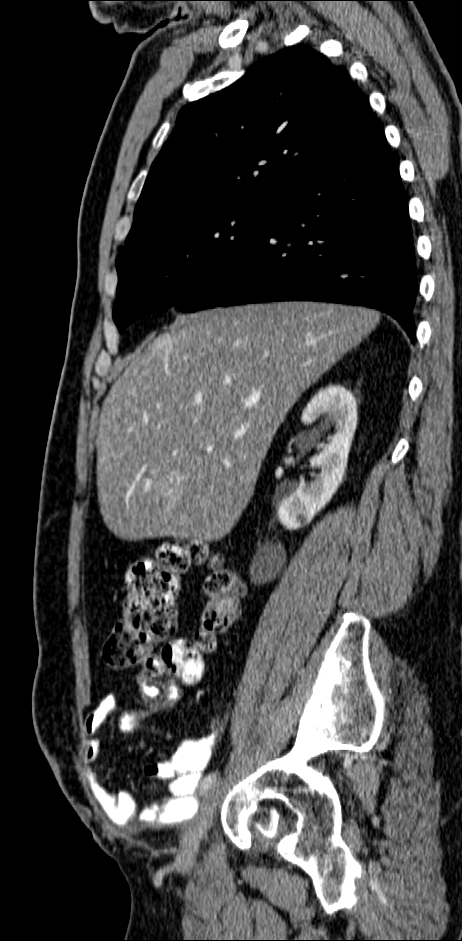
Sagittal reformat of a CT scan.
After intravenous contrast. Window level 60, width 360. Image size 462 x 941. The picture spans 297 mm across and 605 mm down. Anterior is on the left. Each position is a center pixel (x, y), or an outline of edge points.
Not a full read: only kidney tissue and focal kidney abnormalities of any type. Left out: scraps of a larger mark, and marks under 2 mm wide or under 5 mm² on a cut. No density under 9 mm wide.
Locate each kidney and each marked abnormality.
Right kidney tissue: outline (334, 383) (342, 383) (349, 390) (353, 397) (353, 400) (356, 402) (357, 409) (357, 427) (354, 433) (354, 441) (351, 445) (351, 450) (348, 455) (347, 464) (343, 473) (342, 485) (338, 489) (334, 497) (332, 497) (326, 503) (321, 511) (311, 520) (308, 527) (303, 525) (299, 528) (290, 529) (283, 525) (280, 520) (281, 507) (283, 505) (282, 503) (296, 491) (296, 489) (301, 483) (308, 486) (324, 471) (324, 470) (321, 467) (316, 467) (311, 463) (313, 458) (318, 454) (323, 442) (335, 422) (331, 416) (326, 414) (322, 416) (315, 422) (308, 423) (302, 420) (303, 411) (317, 392) (319, 392) (320, 390) (329, 385) (333, 385).
- 29 mm focal abnormality of the right kidney, lower pole, at center (267, 562); on this cut it lies apart from the kidney tissue, which it reaches on other slices; about 15 HU inside, close to water in density.